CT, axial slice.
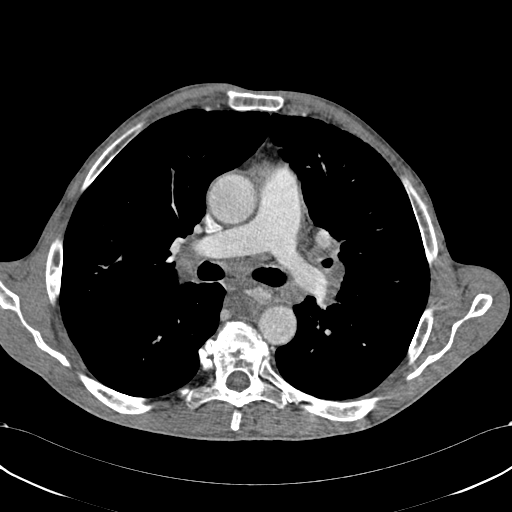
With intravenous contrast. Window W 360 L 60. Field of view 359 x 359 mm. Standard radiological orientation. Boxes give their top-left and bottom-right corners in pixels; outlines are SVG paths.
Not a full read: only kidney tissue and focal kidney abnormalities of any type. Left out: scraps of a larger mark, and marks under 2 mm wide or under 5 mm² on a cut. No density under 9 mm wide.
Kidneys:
The slice lies above the level of the kidney, by roughly 19 cm; no kidney tissue is cut.